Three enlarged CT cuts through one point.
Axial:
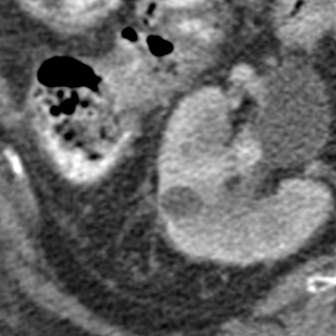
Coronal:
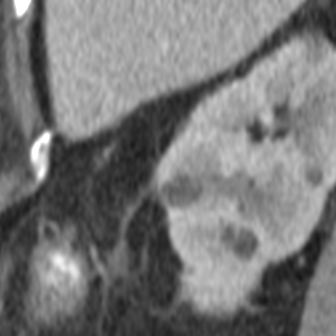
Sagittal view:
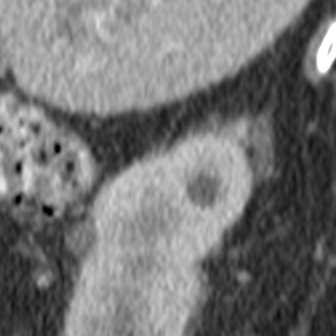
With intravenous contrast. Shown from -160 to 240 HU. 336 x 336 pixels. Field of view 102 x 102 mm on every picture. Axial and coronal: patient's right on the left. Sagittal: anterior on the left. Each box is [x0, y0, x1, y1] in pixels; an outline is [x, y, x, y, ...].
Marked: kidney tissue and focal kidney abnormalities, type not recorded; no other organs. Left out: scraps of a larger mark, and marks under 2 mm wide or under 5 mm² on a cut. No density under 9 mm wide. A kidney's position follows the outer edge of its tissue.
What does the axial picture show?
Right kidney tissue: outline [213, 86, 222, 95, 230, 112, 227, 117, 227, 144, 225, 146, 230, 151, 232, 158, 230, 190, 235, 195, 250, 195, 252, 197, 265, 195, 268, 192, 273, 192, 286, 179, 294, 179, 298, 176, 317, 179, 331, 193, 331, 212, 323, 223, 323, 226, 301, 248, 277, 261, 270, 261, 266, 264, 261, 262, 258, 264, 225, 264, 221, 261, 193, 256, 188, 251, 175, 245, 163, 231, 158, 221, 158, 214, 163, 213, 168, 219, 178, 224, 185, 221, 194, 221, 200, 217, 206, 204, 197, 190, 185, 184, 176, 184, 173, 187, 168, 187, 162, 193, 158, 192, 158, 153, 161, 149, 161, 139, 166, 132, 166, 126, 171, 119, 172, 112, 196, 91, 201, 91], cut through its interpolar region.
| Finding and side | Description | Size on this cut | Attenuation | Position |
|---|---|---|---|---|
| focal lesion, right kidney | lateral part | 14 x 12 mm | average density 10 HU, close to water in density, hypodense to the adjacent parenchyma (100 HU) | [156, 182, 208, 226] |
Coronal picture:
Right kidney tissue: outline [297, 36, 306, 45, 305, 55, 313, 62, 318, 61, 325, 55, 329, 42, 335, 43, 335, 181, 318, 213, 311, 231, 298, 251, 284, 266, 274, 266, 264, 274, 262, 278, 263, 284, 247, 298, 246, 304, 242, 309, 237, 311, 202, 311, 188, 299, 180, 281, 174, 244, 162, 208, 164, 206, 190, 206, 200, 198, 204, 188, 200, 180, 192, 172, 178, 172, 159, 184, 157, 181, 162, 159, 190, 114, 201, 102, 217, 88, 248, 71, 261, 59, 276, 51, 283, 43].
| Finding and side | Description | Size on this cut | Attenuation | Position |
|---|---|---|---|---|
| focal lesion, right kidney | lateral interpolar region | 14 x 11 mm | - | [156, 170, 206, 209] |
| focal lesion, right kidney | - | 13 x 9 mm | - | [219, 224, 261, 262] |
| focal lesion, right kidney | upper pole | 9 x 8 mm | - | [299, 30, 329, 64] |
| focal lesion, right kidney | medial part | 8 x 7 mm | - | [300, 165, 329, 189] |
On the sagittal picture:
Right kidney tissue: outline [211, 127, 234, 127, 242, 133, 247, 150, 245, 169, 248, 173, 249, 185, 246, 200, 231, 218, 222, 233, 216, 253, 206, 273, 201, 294, 191, 312, 190, 320, 183, 335, 64, 335, 67, 312, 73, 290, 80, 277, 86, 257, 98, 240, 94, 235, 95, 215, 99, 197, 106, 186, 119, 173, 133, 164, 144, 160, 156, 152, 173, 148, 185, 138] (cut off by the picture's edge).
| Finding and side | Description | Size on this cut | Attenuation | Position |
|---|---|---|---|---|
| focal lesion, right kidney | anterior part | 14 x 10 mm | - | [64, 214, 100, 263] |
| focal lesion, right kidney | posterior part | 12 x 11 mm | - | [182, 170, 225, 209] |
| focal lesion, right kidney | posterior part | 12 x 10 mm | - | [243, 145, 276, 184] |
The focal lesion at [156, 182, 208, 226] (axial), [156, 170, 206, 209] (coronal) and [182, 170, 225, 209] (sagittal) is one and the same: right kidney, lateral interpolar region, 15 x 12 x 11 mm (transverse x AP x craniocaudal).